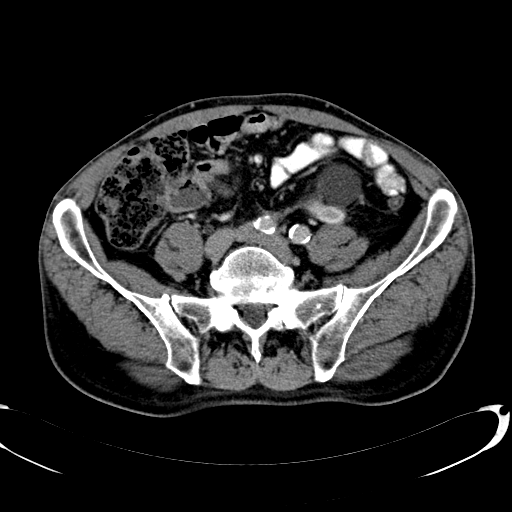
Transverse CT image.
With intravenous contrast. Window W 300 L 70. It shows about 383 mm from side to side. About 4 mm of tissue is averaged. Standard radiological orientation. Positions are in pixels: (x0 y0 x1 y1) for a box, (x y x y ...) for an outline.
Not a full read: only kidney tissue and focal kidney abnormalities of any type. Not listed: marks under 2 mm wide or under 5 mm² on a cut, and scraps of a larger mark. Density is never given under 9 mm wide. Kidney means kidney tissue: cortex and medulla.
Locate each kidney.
The right kidney is not seen on this cut. The left renal parenchyma is at (305 200 348 225), cut through its lower pole.
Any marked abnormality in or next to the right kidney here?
No.
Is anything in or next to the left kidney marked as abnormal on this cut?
No. No focal lesion is recorded in the left kidney on this cut.